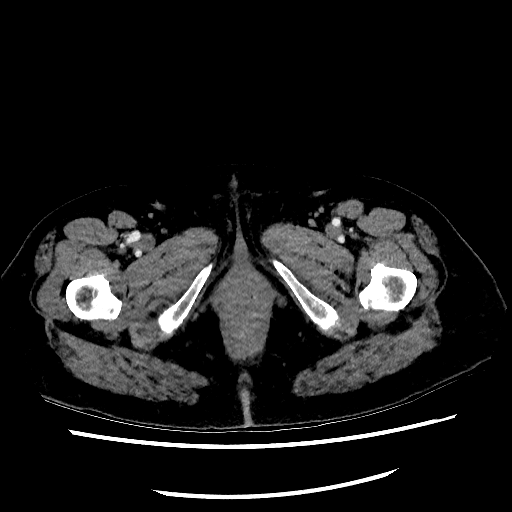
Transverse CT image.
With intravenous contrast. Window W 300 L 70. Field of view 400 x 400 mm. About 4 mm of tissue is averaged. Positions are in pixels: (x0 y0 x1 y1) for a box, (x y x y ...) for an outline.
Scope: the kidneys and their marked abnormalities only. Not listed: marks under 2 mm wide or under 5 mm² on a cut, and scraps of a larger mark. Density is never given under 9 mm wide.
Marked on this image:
The slice lies below the level of the kidneys, by roughly 19 cm; no kidney tissue is cut.